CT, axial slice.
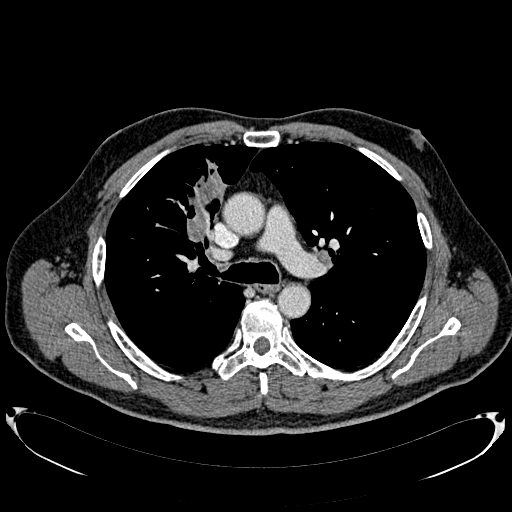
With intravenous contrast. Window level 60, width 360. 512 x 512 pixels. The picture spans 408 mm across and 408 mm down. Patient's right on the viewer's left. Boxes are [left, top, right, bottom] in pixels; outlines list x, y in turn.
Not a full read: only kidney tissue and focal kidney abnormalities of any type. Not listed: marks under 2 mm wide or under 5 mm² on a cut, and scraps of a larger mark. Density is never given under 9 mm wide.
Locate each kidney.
The slice lies above the level of the kidneys, by roughly 20 cm; no kidney tissue is cut.
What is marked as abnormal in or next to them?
None.